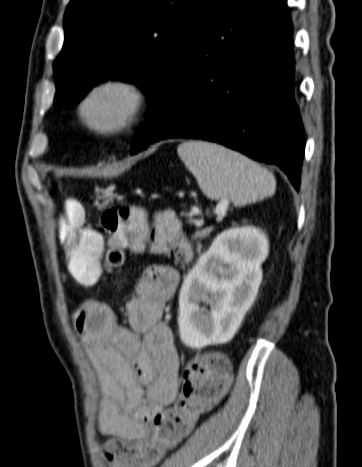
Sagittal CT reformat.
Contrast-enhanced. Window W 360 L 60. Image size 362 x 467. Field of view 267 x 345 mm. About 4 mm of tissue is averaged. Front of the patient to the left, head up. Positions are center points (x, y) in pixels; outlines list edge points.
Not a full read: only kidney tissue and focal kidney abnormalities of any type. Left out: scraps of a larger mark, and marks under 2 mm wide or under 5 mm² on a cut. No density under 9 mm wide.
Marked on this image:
Left kidney tissue: outline (241, 226) (253, 226) (259, 228) (267, 236) (269, 243) (268, 255) (261, 268) (262, 280) (256, 300) (251, 309) (246, 314) (240, 328) (232, 340) (223, 345) (208, 345) (200, 349) (193, 349) (187, 346) (181, 340) (179, 333) (178, 319) (179, 296) (181, 286) (188, 272) (195, 265) (200, 256) (210, 247) (214, 239) (221, 232) (228, 228).
The left kidney shows no marked focal lesion here.